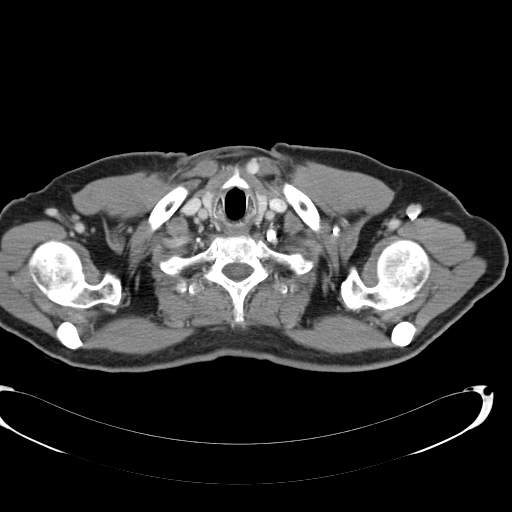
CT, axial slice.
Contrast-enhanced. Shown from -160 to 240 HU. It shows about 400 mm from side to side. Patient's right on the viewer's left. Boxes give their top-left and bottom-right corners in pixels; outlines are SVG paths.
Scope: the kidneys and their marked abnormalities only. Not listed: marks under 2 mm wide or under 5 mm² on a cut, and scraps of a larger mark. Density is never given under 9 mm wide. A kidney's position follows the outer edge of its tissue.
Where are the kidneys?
No kidney is on this slice, which lies roughly 30 cm above the level of the kidney.
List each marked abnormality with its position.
None.